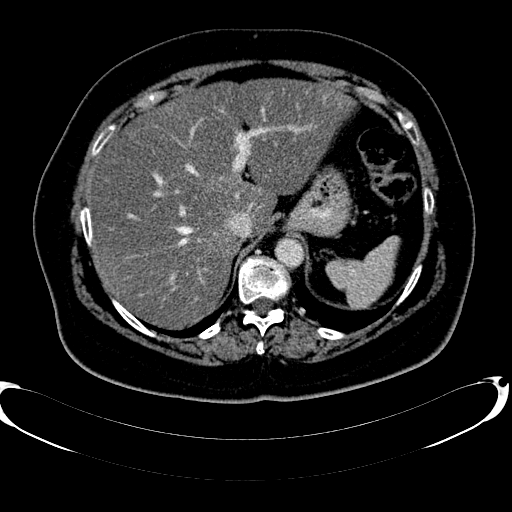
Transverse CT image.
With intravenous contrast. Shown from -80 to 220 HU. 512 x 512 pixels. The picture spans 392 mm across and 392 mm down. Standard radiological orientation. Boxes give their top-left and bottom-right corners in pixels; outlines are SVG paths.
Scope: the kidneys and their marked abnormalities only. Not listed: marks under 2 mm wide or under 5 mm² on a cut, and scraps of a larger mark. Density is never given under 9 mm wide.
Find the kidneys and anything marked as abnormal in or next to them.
The slice lies above the level of the kidneys, by less than 3 cm; no kidney tissue is cut.